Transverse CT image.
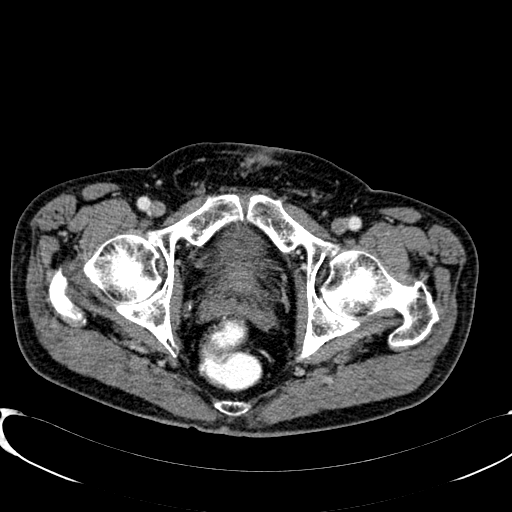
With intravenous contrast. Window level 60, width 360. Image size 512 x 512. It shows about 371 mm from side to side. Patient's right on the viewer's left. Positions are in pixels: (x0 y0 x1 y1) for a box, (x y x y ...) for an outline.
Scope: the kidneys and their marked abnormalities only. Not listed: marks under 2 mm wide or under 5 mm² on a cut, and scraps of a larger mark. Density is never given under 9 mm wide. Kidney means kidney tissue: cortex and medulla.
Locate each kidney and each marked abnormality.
The slice lies below the level of the kidneys, by about 19 cm; no kidney tissue is cut.